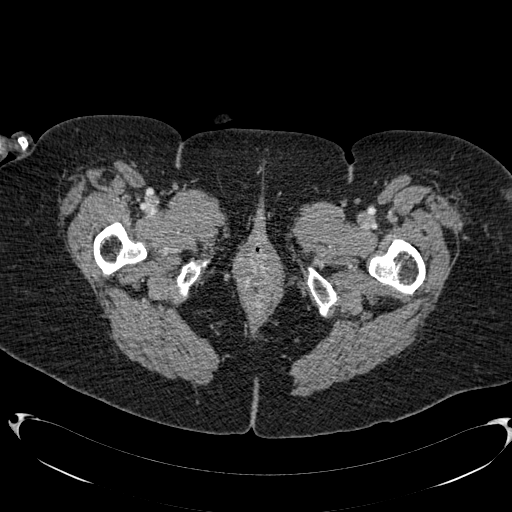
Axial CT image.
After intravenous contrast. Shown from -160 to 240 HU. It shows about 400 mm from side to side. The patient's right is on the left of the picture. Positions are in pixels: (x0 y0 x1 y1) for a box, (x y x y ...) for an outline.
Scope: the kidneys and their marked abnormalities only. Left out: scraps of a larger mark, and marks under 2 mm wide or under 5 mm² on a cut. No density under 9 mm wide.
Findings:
The slice lies below the level of the kidneys, by about 19 cm; no kidney tissue is cut.